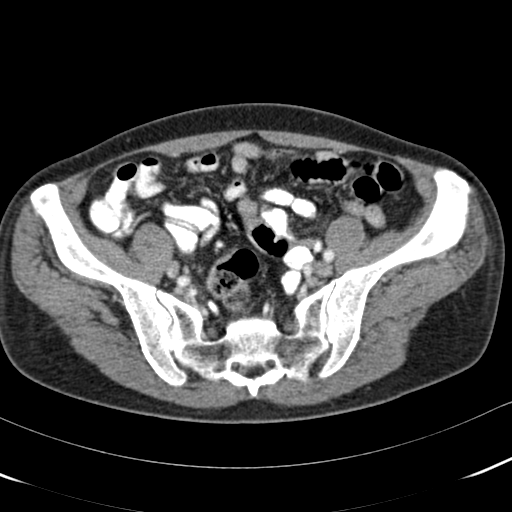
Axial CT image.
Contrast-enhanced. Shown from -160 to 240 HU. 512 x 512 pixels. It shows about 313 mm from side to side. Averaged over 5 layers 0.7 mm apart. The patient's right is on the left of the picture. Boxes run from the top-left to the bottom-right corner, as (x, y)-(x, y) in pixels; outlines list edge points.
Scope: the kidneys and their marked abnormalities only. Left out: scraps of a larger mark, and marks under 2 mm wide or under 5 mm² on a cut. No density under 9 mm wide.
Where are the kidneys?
This slice is roughly 10 cm below the level of the kidneys and shows no kidney.
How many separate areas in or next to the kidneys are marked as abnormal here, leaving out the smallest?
None.